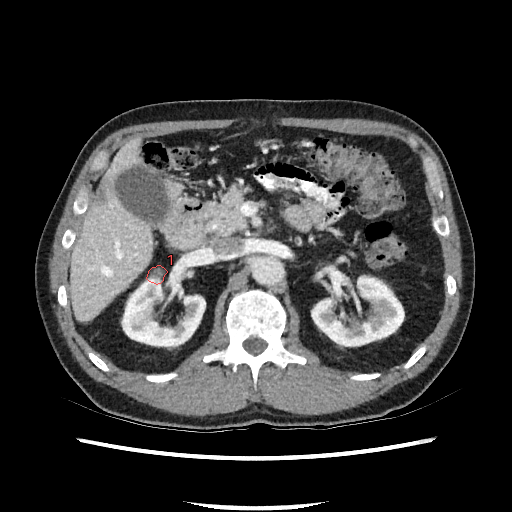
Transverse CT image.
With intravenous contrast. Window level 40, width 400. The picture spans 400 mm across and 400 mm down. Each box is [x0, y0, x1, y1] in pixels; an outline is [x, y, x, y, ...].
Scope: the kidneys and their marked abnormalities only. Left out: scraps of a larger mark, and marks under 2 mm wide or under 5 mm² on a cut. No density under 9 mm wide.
Right kidney tissue: [120, 277, 208, 350]. Left kidney tissue: [309, 273, 406, 349].
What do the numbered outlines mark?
1. Focal abnormality of the right kidney, anterior part, 15 x 11 mm, mean about 55 HU, darker than the nearby kidney tissue (about 165 HU).